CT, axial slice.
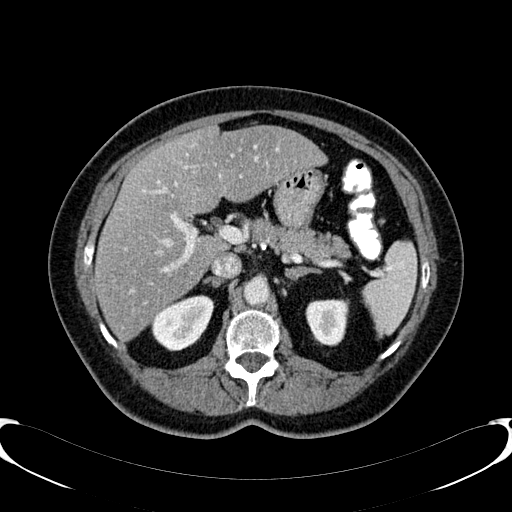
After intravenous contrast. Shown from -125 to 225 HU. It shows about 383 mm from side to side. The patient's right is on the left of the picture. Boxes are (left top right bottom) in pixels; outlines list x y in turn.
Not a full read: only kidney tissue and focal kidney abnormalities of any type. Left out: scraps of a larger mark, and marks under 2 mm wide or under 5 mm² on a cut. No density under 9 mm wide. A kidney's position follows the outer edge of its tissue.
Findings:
The right renal parenchyma is at (151 294 215 353), at the level of its upper pole. The left renal parenchyma is at (304 298 351 348); the slice crosses its upper pole.
No focal abnormality is marked in either kidney on this image.